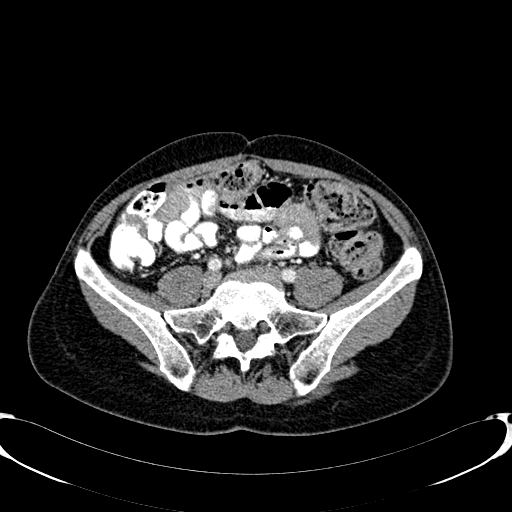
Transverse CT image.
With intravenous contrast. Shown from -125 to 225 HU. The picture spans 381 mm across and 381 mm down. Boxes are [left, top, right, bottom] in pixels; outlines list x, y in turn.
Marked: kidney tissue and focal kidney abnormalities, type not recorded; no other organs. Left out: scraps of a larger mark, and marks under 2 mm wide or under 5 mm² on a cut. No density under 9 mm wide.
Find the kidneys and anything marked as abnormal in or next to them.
The slice lies below the level of the kidneys, by roughly 7 cm; no kidney tissue is cut.